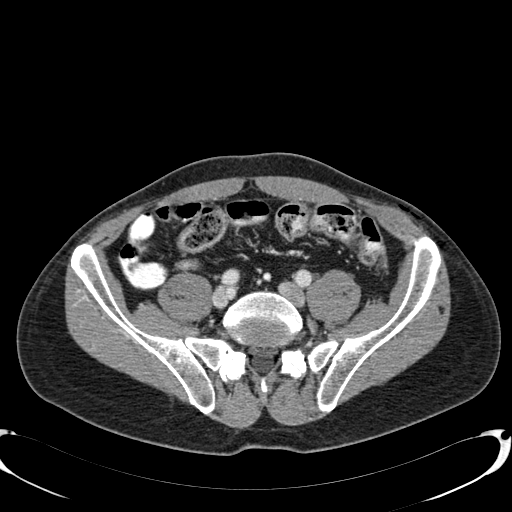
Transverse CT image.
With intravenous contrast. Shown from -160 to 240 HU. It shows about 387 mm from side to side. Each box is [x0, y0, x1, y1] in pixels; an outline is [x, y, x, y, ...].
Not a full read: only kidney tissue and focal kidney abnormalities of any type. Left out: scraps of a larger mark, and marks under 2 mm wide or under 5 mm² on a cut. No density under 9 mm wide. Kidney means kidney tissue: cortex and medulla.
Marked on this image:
The slice lies below the level of the kidney, by roughly 11 cm; no kidney tissue is cut.